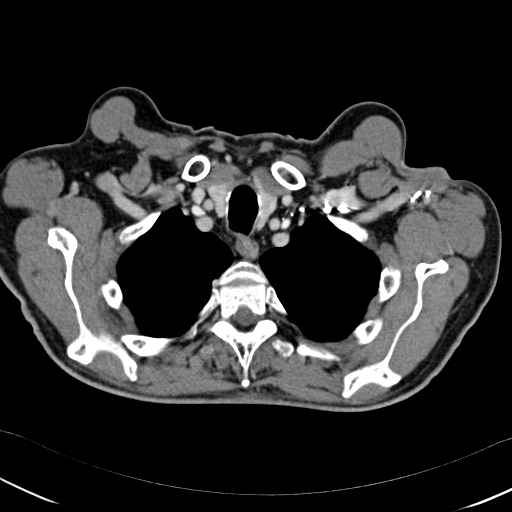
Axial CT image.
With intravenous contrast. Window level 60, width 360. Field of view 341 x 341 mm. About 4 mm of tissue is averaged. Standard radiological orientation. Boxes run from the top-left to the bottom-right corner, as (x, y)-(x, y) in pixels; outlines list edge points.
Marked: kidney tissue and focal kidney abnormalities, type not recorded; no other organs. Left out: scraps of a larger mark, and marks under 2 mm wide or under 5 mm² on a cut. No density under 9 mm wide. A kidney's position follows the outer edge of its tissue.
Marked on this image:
The slice lies above the level of the kidneys, by about 23 cm; no kidney tissue is cut.